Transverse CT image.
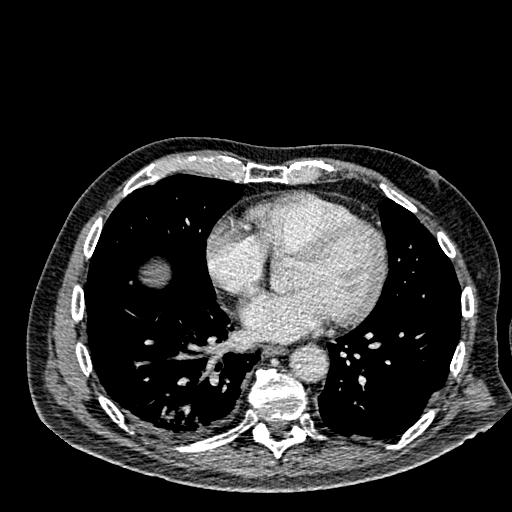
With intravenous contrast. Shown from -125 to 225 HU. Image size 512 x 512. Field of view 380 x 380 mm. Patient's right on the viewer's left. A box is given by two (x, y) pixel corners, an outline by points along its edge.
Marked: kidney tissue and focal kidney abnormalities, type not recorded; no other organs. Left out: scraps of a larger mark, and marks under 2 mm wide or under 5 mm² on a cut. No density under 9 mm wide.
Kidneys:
This slice is about 10 cm above the level of the kidney and shows no kidney.